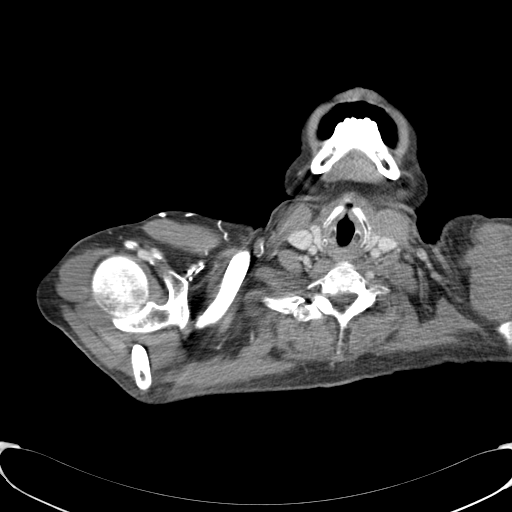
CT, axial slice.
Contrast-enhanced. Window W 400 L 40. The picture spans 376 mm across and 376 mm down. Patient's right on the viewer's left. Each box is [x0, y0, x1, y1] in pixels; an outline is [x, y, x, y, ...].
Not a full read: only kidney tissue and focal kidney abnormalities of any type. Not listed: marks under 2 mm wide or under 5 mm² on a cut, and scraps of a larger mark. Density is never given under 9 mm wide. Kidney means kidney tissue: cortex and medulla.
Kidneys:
This slice is about 27 cm above the level of the kidneys and shows no kidney.